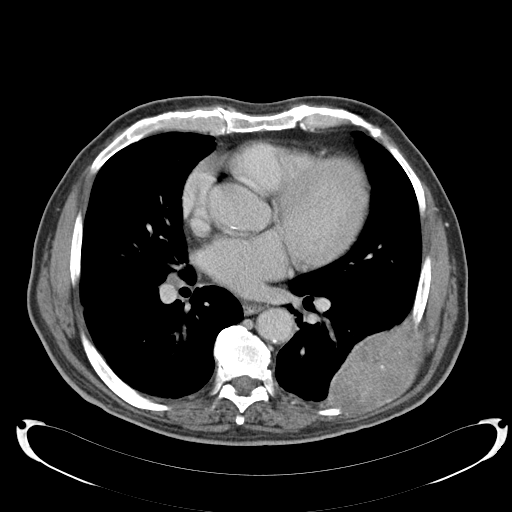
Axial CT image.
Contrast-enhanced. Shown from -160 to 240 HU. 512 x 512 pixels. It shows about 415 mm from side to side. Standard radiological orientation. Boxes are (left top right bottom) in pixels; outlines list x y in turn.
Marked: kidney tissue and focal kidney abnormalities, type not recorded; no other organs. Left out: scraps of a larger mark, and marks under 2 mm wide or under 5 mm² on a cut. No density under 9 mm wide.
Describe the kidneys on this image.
No kidney is on this slice, which lies about 15 cm above the level of the kidneys.